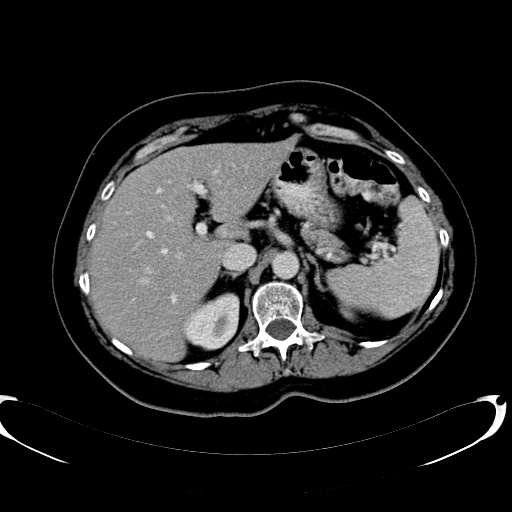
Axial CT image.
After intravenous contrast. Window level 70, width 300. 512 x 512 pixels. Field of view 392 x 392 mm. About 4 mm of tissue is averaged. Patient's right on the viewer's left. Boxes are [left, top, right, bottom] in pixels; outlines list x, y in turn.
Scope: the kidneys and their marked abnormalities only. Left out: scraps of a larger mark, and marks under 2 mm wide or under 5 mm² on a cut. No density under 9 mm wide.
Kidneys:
Right kidney tissue: [183, 292, 242, 352], cut through its upper pole. The left renal parenchyma is at [340, 306, 353, 321].
No abnormality is recorded in either kidney on this cut.